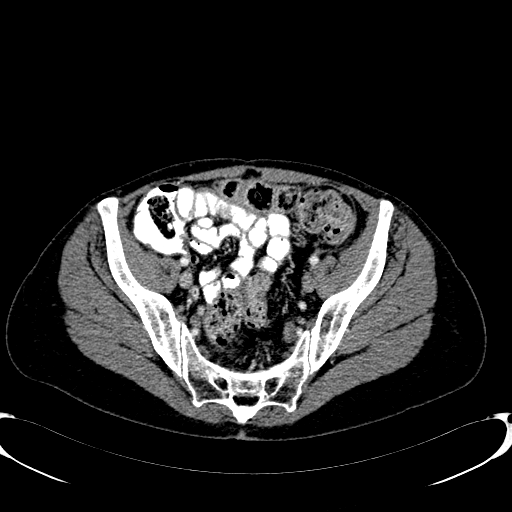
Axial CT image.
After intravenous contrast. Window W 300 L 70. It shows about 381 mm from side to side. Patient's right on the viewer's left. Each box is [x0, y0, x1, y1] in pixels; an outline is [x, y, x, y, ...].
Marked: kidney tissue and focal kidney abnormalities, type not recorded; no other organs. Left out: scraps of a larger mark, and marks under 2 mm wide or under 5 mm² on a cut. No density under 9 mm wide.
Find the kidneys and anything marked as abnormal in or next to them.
This slice is about 11 cm below the level of the kidneys and shows no kidney.